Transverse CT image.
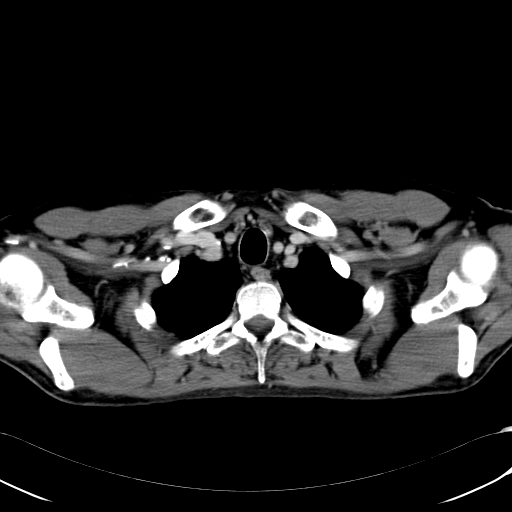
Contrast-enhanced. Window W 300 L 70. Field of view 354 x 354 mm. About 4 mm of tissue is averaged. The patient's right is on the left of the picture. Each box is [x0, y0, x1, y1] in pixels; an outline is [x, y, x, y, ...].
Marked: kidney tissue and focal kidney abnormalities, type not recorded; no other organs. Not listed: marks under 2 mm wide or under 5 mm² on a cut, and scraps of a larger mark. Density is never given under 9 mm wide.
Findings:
This slice is about 28 cm above the level of the kidneys and shows no kidney.